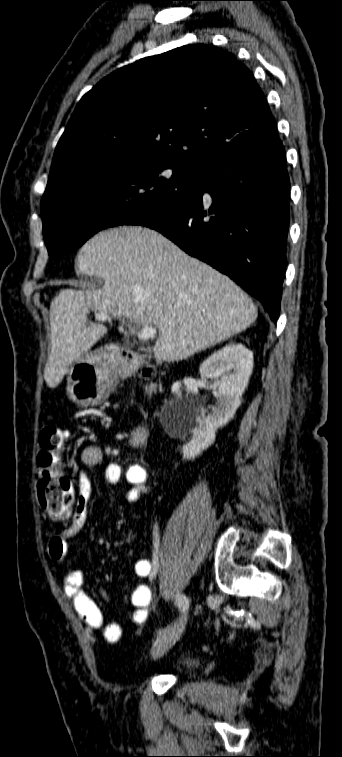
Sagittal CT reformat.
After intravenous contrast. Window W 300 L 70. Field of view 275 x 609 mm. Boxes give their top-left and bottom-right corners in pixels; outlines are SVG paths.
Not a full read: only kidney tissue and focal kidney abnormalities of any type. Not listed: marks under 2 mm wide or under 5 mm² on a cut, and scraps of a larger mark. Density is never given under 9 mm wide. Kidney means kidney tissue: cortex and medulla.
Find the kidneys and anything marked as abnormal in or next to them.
Right kidney x1=181 y1=341 x2=255 y2=461.
[{"finding": "focal abnormality", "kidney": "right", "site": "upper pole", "size": "0.8 x 0.4 cm", "location": "x1=226 y1=340 x2=238 y2=347"}]